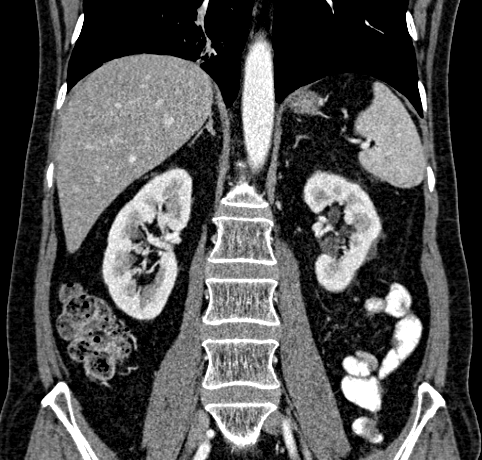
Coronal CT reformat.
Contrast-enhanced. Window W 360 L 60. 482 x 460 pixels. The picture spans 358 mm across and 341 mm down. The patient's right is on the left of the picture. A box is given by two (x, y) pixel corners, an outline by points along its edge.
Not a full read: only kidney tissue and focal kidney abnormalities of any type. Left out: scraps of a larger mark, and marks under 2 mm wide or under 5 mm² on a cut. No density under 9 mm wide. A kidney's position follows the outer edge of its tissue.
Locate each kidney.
Right kidney tissue: outline (171, 169) (183, 169) (189, 174) (192, 181) (192, 196) (189, 221) (185, 228) (179, 231) (174, 231) (172, 229) (167, 228) (163, 225) (163, 215) (166, 211) (166, 208) (164, 206) (159, 214) (155, 216) (152, 222) (146, 224) (143, 228) (141, 228) (136, 236) (132, 239) (132, 242) (135, 249) (131, 253) (131, 257) (132, 267) (135, 271) (134, 277) (136, 280) (136, 285) (139, 289) (145, 288) (155, 280) (161, 267) (159, 262) (161, 260) (162, 253) (166, 250) (171, 250) (173, 252) (176, 262) (178, 264) (178, 273) (174, 283) (174, 287) (169, 295) (169, 298) (162, 312) (151, 320) (135, 319) (124, 312) (116, 304) (104, 280) (103, 260) (108, 246) (109, 232) (119, 212) (138, 194) (144, 186) (151, 180) (153, 180) (155, 177). Left kidney tissue: outline (315, 172) (336, 174) (347, 180) (359, 184) (367, 193) (372, 204) (375, 207) (376, 213) (379, 216) (381, 223) (380, 235) (372, 245) (364, 262) (357, 270) (355, 277) (343, 291) (337, 293) (327, 291) (319, 283) (317, 276) (315, 274) (315, 262) (321, 254) (325, 254) (333, 258) (341, 259) (345, 252) (349, 250) (349, 240) (353, 231) (345, 223) (344, 211) (346, 206) (343, 202) (334, 202) (331, 205) (327, 205) (321, 212) (311, 211) (306, 204) (305, 199) (303, 197) (303, 191) (305, 189) (307, 181).
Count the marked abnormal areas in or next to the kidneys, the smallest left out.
None.
No abnormality is recorded in either kidney on this cut.